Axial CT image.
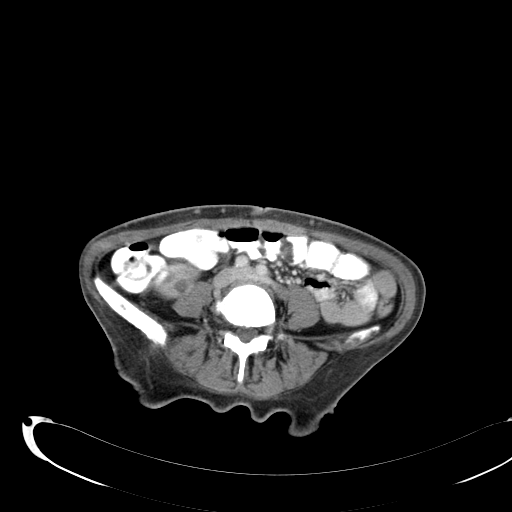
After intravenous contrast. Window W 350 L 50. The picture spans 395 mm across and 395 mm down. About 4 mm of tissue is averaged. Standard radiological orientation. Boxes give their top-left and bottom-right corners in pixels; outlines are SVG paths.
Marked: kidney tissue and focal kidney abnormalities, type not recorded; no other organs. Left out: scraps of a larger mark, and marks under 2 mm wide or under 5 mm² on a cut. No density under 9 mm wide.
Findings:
Right kidney tissue: outline M173 265H185L192 268L196 271L197 278L193 285L185 291L184 289L182 290L183 287L182 283H177L175 287L178 290H180L181 294H179L175 297H164L158 294L154 290V286L162 280L167 269Z, at the level of its lower pole. No left kidney on this image.
7 by 6 mm abnormality of the right kidney, at x1=174 y1=282 x2=184 y2=291.